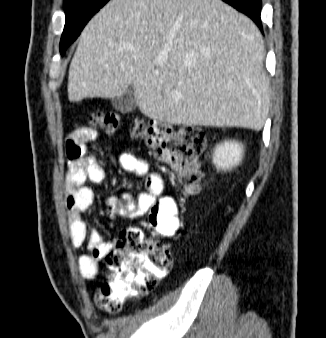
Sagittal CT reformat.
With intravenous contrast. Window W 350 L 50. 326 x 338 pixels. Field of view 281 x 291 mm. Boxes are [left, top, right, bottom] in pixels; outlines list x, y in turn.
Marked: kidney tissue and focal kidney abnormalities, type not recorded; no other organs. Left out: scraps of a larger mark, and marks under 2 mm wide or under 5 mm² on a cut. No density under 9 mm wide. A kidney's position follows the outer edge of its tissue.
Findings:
Right kidney tissue: outline [224, 143, 230, 143, 233, 145, 240, 146, 242, 148, 241, 158, 235, 165, 229, 169, 218, 169, 215, 164, 214, 155, 216, 151, 216, 148].
The right kidney shows no marked focal lesion here.